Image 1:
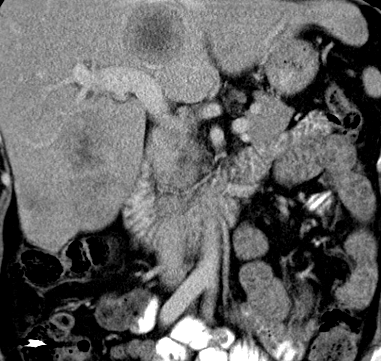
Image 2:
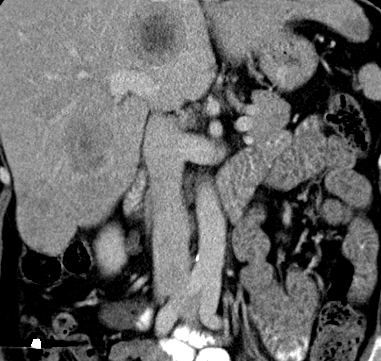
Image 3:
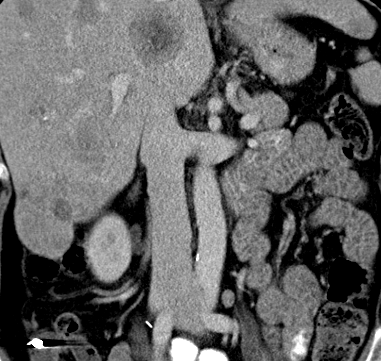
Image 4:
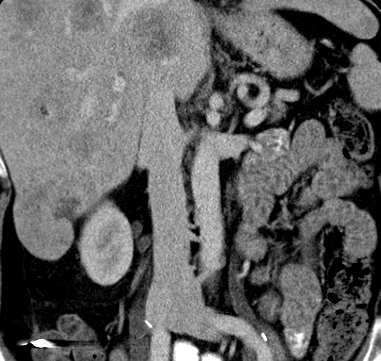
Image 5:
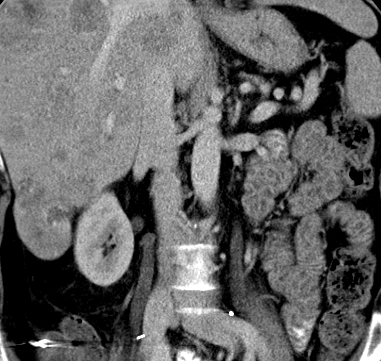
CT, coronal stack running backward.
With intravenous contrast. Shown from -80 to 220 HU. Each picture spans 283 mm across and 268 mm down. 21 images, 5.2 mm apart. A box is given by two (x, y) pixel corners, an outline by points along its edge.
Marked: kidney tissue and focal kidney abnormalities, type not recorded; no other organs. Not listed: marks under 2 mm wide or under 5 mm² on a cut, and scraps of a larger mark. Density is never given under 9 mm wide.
Right kidney: first seen on image 2. Image 4: right kidney (78, 203)-(135, 287). No focal lesion is marked on images 1 to 5.
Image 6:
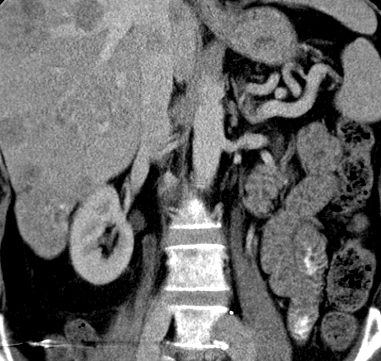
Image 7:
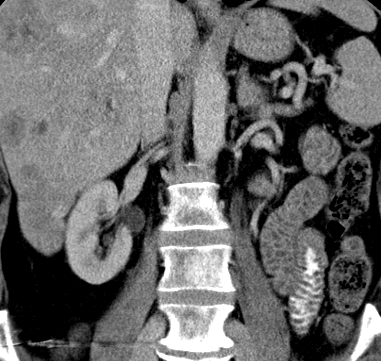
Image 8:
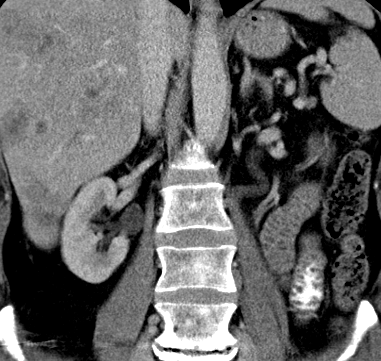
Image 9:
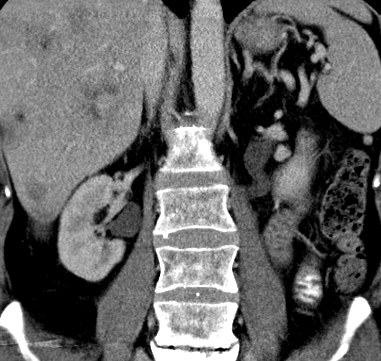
Left kidney: first seen on image 9. On image 9, right kidney (56, 172)-(127, 283) and left kidney (273, 127)-(315, 199). No focal lesion is marked on images 6 to 9.
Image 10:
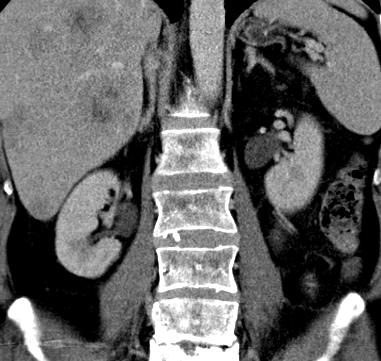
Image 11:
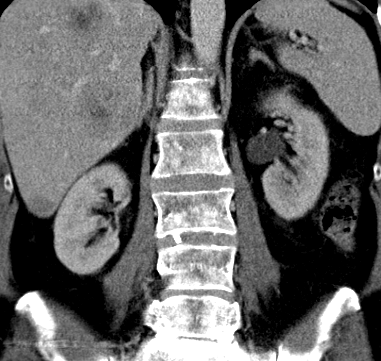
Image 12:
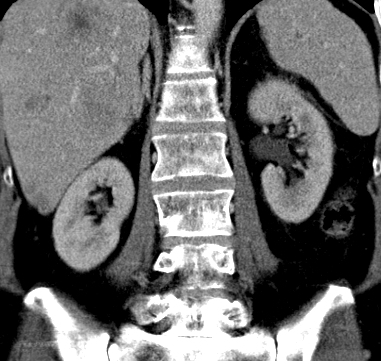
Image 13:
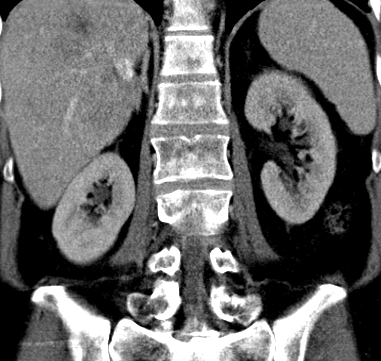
Image 11: right kidney (52, 163)-(130, 276) and left kidney (261, 89)-(331, 221).
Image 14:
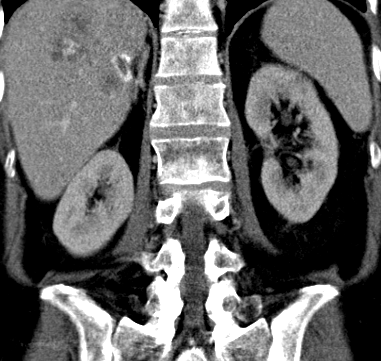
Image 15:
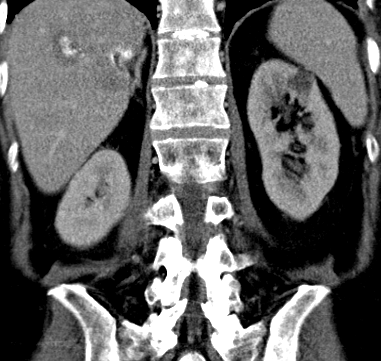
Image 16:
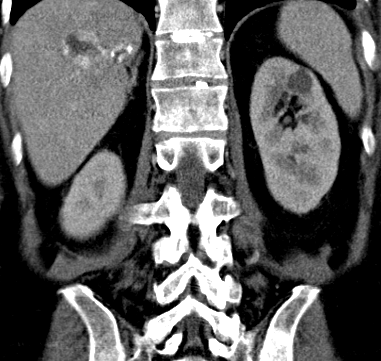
Image 14: right kidney (51, 147)-(136, 257) and left kidney (243, 62)-(341, 225). A focal lesion on the left continues beyond image 16.
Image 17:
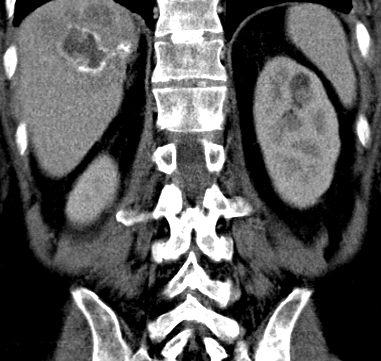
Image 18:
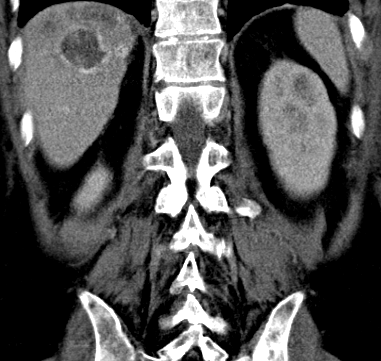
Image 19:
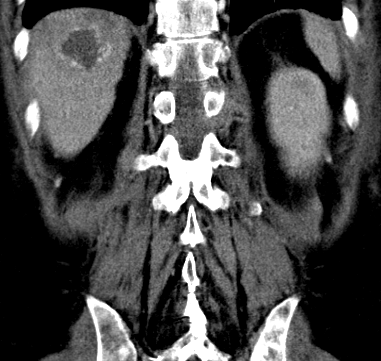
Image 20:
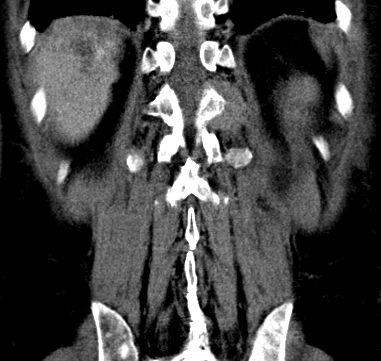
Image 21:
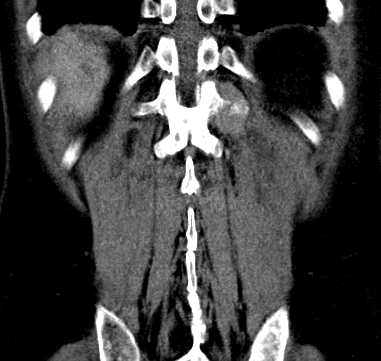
The left kidney has a focal lesion of 20 x 19 mm, lateral upper pole, seen from image 14 to 18; on image 16 it is at outline (300, 69) (307, 70) (312, 79) (312, 86) (310, 90) (310, 93) (307, 95) (294, 94) (291, 91) (288, 90) (286, 86) (288, 77) (297, 70); mean about 10 HU, close to water in density. Right kidney: last seen on image 18. The left kidney ends on image 20.
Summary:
Right kidney: about 12 cm long, about 180 mL of kidney tissue.
The left kidney measures about 12.5 cm from pole to pole (tissue volume about 200 mL), with one marked focal lesion.